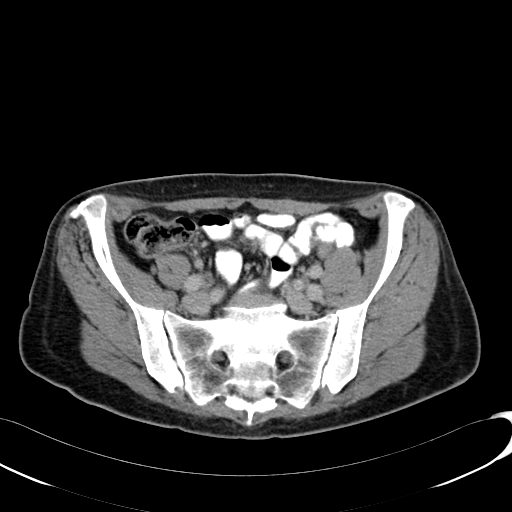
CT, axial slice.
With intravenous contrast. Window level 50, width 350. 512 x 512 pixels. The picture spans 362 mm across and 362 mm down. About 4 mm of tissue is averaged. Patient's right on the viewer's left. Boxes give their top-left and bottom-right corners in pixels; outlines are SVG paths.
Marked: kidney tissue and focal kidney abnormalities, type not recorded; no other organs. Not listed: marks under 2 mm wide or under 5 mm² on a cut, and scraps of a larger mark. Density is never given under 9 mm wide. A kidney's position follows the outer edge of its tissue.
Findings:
The slice lies below the level of the kidneys, by roughly 10 cm; no kidney tissue is cut.